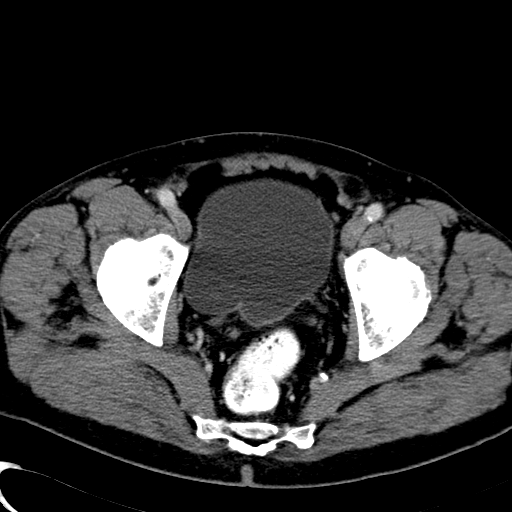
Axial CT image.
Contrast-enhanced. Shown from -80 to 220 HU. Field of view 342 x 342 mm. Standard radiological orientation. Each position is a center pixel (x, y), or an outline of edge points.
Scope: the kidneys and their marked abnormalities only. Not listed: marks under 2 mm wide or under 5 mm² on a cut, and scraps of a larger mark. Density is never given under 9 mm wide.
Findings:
This slice is about 13 cm below the level of the kidneys and shows no kidney.